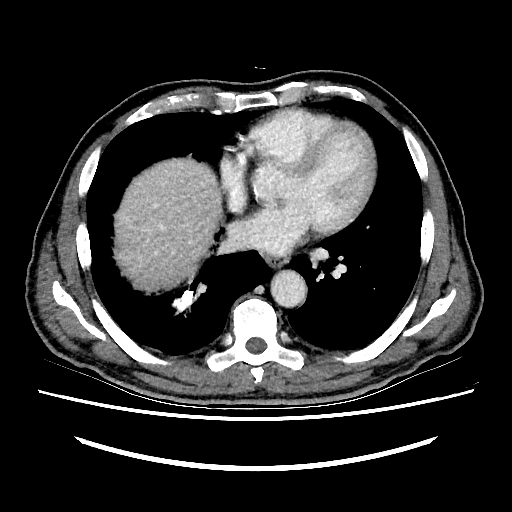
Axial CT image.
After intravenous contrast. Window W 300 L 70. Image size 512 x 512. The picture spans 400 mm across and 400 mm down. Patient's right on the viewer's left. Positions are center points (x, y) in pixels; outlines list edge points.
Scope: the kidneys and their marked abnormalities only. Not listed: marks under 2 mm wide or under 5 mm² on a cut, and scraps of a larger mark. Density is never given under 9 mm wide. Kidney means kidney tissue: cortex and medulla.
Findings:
The slice lies above the level of the kidneys, by about 9 cm; no kidney tissue is cut.